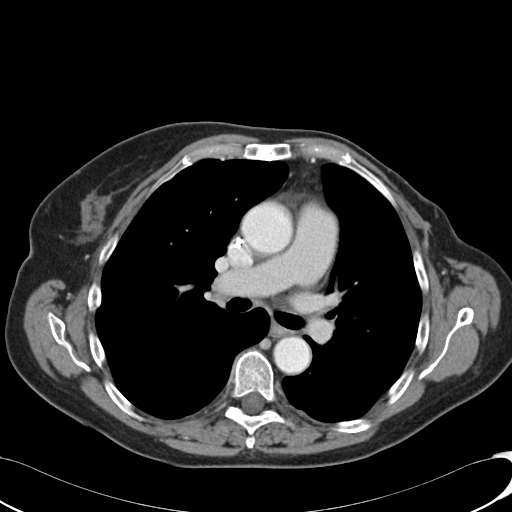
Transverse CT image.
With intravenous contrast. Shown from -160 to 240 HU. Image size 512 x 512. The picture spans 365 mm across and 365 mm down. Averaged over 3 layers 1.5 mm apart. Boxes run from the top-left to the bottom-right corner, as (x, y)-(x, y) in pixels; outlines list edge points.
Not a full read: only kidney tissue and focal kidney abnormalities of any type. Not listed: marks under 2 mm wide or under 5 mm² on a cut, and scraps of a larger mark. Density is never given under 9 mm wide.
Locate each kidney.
No kidney is on this slice, which lies about 12 cm above the level of the kidneys.
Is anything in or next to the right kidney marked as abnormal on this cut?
No.
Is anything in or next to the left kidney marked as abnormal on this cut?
No.